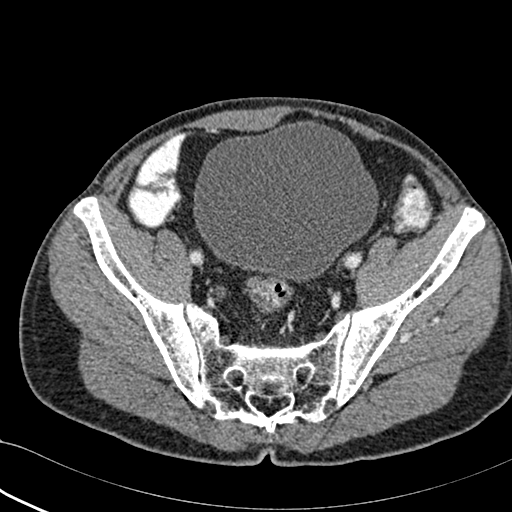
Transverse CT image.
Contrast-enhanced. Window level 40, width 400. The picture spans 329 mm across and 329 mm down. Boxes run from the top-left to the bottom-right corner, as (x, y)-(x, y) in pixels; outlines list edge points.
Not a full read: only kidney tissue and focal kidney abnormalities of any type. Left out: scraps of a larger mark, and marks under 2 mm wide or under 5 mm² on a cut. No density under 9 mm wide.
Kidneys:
This slice is about 11 cm below the level of the kidney and shows no kidney.